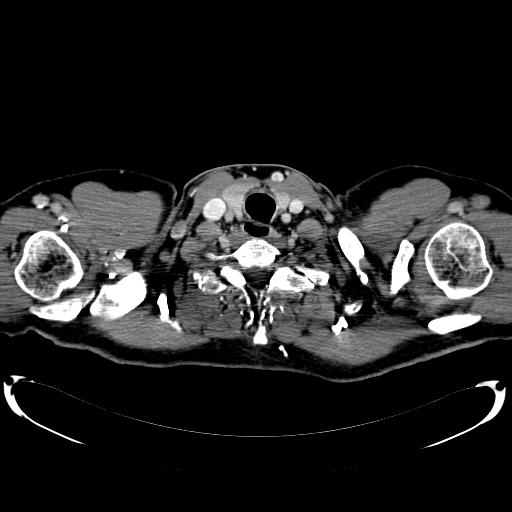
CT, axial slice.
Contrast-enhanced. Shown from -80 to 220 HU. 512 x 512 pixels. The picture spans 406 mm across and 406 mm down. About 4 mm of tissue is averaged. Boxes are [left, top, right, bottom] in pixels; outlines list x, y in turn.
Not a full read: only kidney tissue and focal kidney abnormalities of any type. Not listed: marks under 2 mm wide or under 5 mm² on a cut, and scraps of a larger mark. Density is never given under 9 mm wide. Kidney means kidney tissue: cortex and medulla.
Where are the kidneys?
No kidney is on this slice, which lies about 31 cm above the level of the kidneys.
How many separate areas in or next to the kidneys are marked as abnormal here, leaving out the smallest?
None.